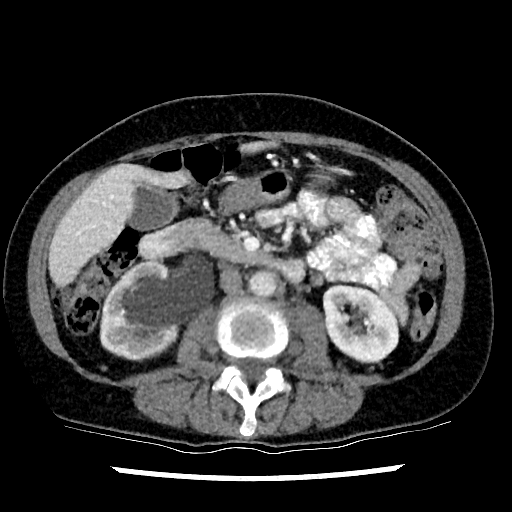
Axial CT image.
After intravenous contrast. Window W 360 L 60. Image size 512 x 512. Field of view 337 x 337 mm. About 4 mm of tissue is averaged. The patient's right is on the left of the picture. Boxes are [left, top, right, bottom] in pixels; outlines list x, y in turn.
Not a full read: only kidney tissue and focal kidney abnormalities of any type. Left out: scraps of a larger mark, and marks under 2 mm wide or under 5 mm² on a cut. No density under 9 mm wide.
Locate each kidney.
Right kidney tissue: outline [141, 263, 161, 264, 162, 266, 166, 267, 169, 277, 167, 278, 167, 280, 161, 280, 160, 278, 145, 278, 144, 280, 139, 281, 134, 287, 130, 287, 126, 291, 125, 298, 123, 299, 123, 303, 125, 304, 126, 318, 128, 319, 129, 324, 136, 330, 143, 330, 144, 328, 153, 328, 154, 330, 157, 330, 158, 328, 166, 327, 167, 325, 175, 325, 176, 330, 178, 331, 178, 336, 176, 337, 175, 342, 167, 349, 167, 351, 162, 352, 161, 354, 157, 354, 156, 356, 144, 360, 128, 360, 124, 357, 115, 356, 102, 345, 102, 340, 100, 339, 100, 331, 102, 330, 102, 314, 103, 308, 105, 307, 106, 302, 108, 301, 109, 292, 111, 291, 112, 287, 122, 279, 123, 275, 128, 270, 136, 266, 137, 264]. Left kidney tissue: outline [336, 286, 360, 287, 361, 289, 371, 290, 373, 293, 380, 296, 387, 302, 390, 309, 392, 310, 393, 315, 397, 318, 398, 329, 400, 330, 400, 340, 398, 341, 397, 348, 394, 349, 389, 356, 386, 359, 382, 360, 380, 363, 363, 363, 359, 362, 358, 360, 352, 359, 351, 357, 346, 356, 344, 352, 340, 351, 331, 340, 330, 335, 328, 334, 328, 329, 326, 327, 323, 298, 325, 292, 328, 289].
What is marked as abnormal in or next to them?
No lesion is recorded in either kidney on this cut.